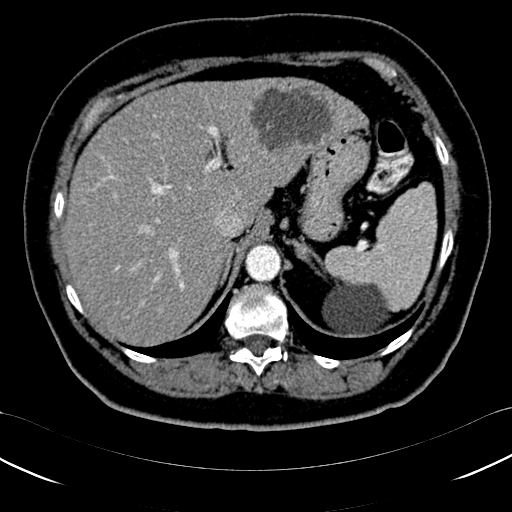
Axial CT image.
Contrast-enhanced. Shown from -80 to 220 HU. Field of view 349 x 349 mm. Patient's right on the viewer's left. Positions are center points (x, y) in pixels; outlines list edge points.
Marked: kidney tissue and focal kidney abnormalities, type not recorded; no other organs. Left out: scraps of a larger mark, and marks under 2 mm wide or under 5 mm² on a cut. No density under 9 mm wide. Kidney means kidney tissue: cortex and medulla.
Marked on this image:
No right kidney on this image. No left kidney tissue is outlined on this cut, only the focal lesion.
- 45 mm focal lesion of the left kidney, outline (343, 283) (354, 285) (366, 283) (375, 284) (386, 302) (388, 310) (388, 316) (386, 320) (371, 331) (356, 334) (343, 334) (335, 332) (330, 329) (323, 321) (322, 305) (329, 292) (335, 286); mean about 5 HU, close to water in density.